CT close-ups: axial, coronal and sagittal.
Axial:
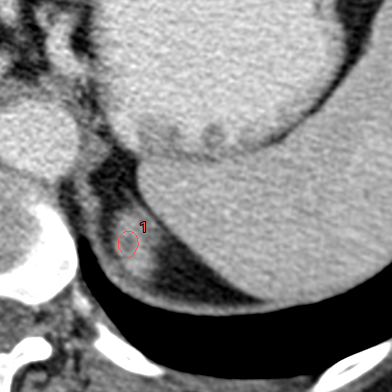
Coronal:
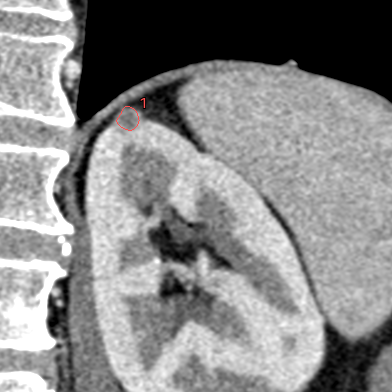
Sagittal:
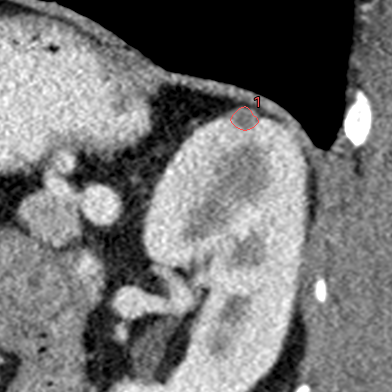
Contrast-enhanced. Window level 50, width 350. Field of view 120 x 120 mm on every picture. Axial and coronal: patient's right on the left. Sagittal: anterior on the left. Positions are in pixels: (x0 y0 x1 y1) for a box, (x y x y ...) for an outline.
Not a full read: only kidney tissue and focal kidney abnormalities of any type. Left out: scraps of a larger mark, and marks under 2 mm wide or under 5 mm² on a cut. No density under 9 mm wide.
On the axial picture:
Left kidney tissue: outline (124 211 141 211 152 222 155 229 155 236 159 239 155 243 155 270 150 280 144 283 134 283 131 280 130 274 124 270 120 262 123 254 129 256 133 253 137 245 135 236 131 233 126 233 120 238 119 245 113 245 113 230 116 225 116 219 119 218), cut through its upper pole.
1. 7 mm abnormality of the left kidney.
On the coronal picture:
Left kidney tissue: outline (138 113 161 122 182 136 195 149 213 157 234 171 242 180 248 183 259 200 284 229 296 252 301 270 306 277 309 292 323 321 325 335 325 348 321 361 314 376 301 391 278 391 269 386 252 387 252 391 127 391 117 376 105 351 100 319 96 309 88 185 92 153 103 130 113 121 118 121 127 128 132 128 137 122 136 116) (partly outside the picture).
1. The left kidney has an abnormality of 7 mm, upper pole.
Marked but not outlined on the picture:
Abnormality of the left kidney, at (248 384 280 391); partly outside the picture.
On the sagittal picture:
Left kidney tissue: outline (229 113 233 114 233 122 241 128 253 126 257 121 255 117 257 114 275 121 284 122 295 130 301 141 306 173 306 225 303 238 301 269 296 282 291 320 281 347 270 370 247 391 115 391 119 384 125 382 164 385 188 352 191 330 194 322 201 313 208 290 195 272 173 265 154 263 150 260 145 246 147 214 162 176 177 157 182 145 204 123) (partly outside the picture).
1. 8 mm abnormality of the left kidney, upper pole.
The abnormality at (118 231 139 258) (axial), (116 106 140 131) (coronal) and (230 106 259 131) (sagittal) is one and the same: left kidney, upper pole, transverse 6 mm, AP 8 mm, craniocaudal 6 mm.